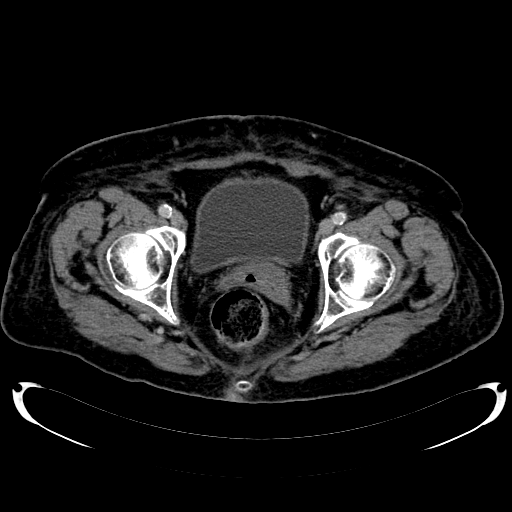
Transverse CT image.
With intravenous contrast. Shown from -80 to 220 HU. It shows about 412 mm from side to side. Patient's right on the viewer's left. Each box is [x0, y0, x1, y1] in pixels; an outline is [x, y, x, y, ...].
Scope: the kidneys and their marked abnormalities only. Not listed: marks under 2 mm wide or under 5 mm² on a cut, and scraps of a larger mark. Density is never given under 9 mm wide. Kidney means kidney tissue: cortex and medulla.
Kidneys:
This slice is roughly 15 cm below the level of the kidneys and shows no kidney.